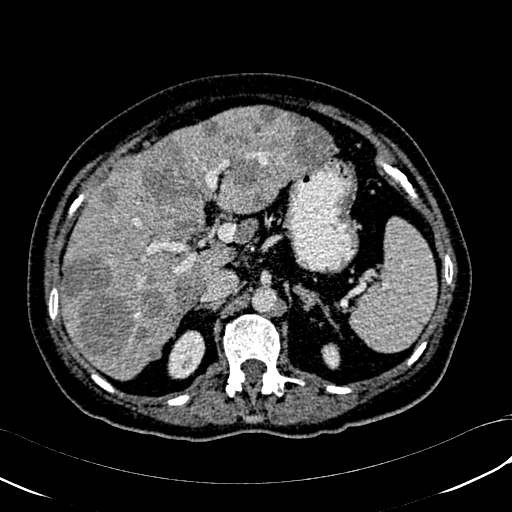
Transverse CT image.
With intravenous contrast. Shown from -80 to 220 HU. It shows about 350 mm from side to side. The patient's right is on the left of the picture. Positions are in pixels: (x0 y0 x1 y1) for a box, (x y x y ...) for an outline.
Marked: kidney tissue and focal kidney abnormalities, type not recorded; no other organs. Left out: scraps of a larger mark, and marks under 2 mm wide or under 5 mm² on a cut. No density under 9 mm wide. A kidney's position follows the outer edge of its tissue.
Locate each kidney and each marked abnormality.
Right kidney tissue: outline (189 331 196 331 202 337 205 346 204 354 197 369 187 378 172 379 168 373 168 358 178 339 184 333), at the level of its upper pole. Left kidney tissue: outline (326 344 333 344 339 350 339 365 338 368 334 369 331 368 327 364 326 361 323 359 322 348), cut through its upper pole.
No focal abnormality is marked in either kidney on this image.